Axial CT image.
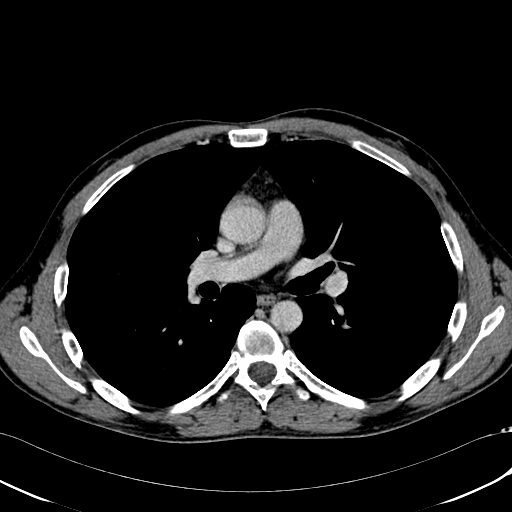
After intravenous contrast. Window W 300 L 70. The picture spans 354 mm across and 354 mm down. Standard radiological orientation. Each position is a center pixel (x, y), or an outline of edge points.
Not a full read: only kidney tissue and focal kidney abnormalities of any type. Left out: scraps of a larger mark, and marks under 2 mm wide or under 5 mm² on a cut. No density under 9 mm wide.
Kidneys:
This slice is roughly 17 cm above the level of the kidneys and shows no kidney.